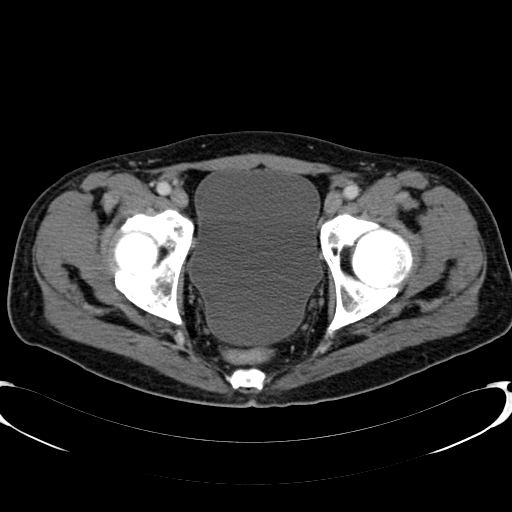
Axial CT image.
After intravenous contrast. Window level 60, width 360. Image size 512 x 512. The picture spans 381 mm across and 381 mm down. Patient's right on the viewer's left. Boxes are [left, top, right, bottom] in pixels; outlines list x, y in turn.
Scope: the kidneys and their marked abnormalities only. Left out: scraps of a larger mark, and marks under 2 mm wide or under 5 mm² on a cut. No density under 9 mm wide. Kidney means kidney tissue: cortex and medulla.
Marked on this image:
The slice lies below the level of the kidneys, by about 18 cm; no kidney tissue is cut.